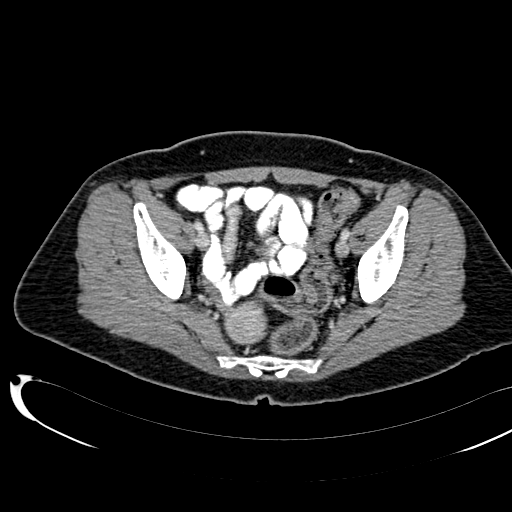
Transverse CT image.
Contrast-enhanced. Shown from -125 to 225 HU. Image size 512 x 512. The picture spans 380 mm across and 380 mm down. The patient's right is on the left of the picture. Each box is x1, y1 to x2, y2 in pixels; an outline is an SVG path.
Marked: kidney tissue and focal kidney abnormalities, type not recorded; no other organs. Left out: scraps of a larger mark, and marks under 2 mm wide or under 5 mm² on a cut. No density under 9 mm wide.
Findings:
The slice lies below the level of the kidneys, by roughly 12 cm; no kidney tissue is cut.